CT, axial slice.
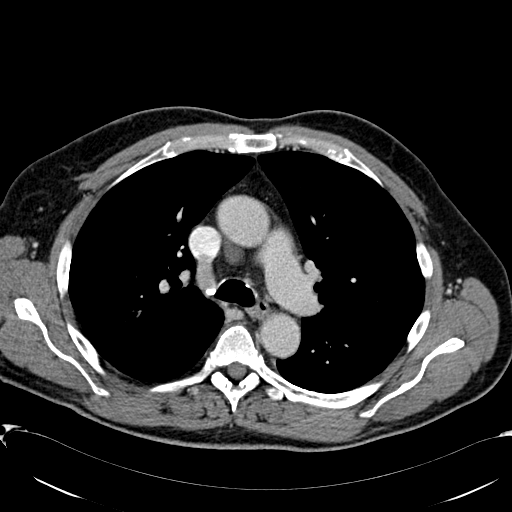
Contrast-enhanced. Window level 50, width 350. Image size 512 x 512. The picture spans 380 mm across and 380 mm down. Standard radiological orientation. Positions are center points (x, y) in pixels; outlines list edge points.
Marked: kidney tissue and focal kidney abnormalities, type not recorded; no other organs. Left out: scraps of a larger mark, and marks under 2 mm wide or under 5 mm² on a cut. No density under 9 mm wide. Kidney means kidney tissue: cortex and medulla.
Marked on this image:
No kidney is on this slice, which lies about 19 cm above the level of the kidney.